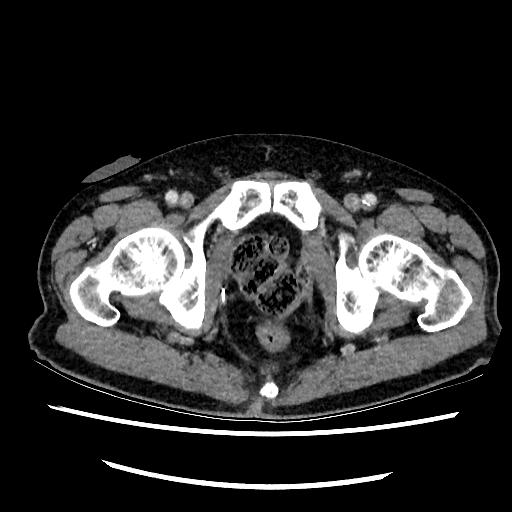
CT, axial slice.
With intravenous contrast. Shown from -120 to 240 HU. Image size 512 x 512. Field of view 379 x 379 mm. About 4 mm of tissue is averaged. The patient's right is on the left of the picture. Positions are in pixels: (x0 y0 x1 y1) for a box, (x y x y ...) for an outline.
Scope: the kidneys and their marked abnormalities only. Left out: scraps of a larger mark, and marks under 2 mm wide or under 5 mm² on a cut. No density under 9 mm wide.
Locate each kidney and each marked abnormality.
The slice lies below the level of the kidneys, by roughly 20 cm; no kidney tissue is cut.